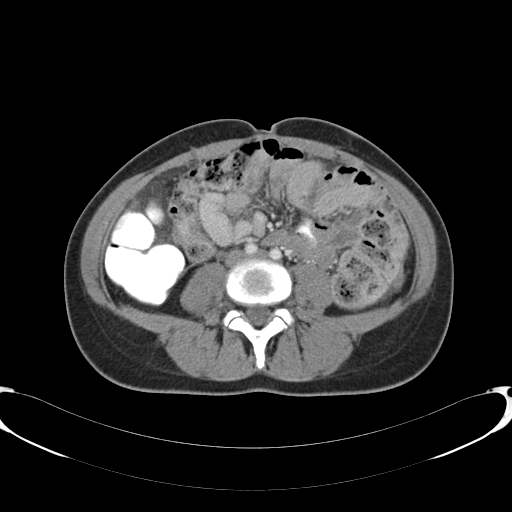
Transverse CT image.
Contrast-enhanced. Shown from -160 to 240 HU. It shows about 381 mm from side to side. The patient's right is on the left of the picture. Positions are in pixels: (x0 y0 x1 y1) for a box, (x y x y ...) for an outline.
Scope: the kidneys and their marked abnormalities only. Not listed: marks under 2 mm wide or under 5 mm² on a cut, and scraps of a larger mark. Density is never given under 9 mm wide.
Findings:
The slice lies below the level of the kidneys, by less than 3 cm; no kidney tissue is cut.